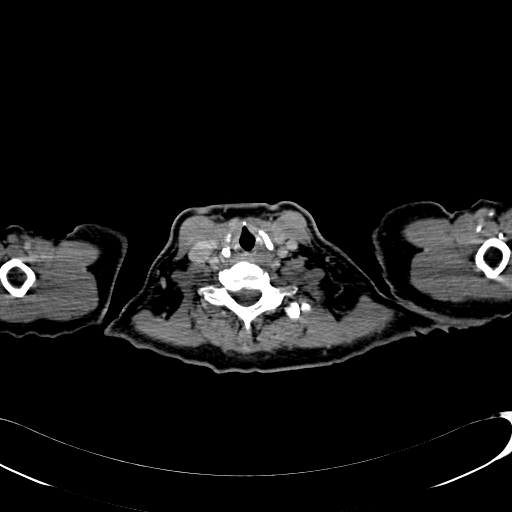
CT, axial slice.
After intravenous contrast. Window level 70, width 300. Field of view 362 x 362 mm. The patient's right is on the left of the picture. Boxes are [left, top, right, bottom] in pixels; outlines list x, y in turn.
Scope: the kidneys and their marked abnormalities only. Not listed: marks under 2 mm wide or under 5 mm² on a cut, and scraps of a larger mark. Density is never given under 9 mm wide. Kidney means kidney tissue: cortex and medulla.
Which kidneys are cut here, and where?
The slice lies above the level of the kidneys, by roughly 24 cm; no kidney tissue is cut.
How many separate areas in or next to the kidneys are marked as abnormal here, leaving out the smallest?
None.